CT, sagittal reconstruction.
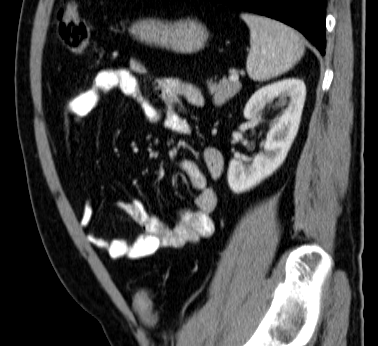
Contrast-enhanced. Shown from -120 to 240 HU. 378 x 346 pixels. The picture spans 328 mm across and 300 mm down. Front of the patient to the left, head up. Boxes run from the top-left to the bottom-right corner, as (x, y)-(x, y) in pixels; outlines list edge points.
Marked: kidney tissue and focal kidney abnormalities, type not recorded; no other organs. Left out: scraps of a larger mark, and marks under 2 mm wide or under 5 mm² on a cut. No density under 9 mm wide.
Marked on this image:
Left kidney tissue: outline (288, 78) (298, 78) (304, 81) (306, 87) (306, 99) (300, 117) (299, 128) (288, 154) (284, 162) (273, 173) (255, 187) (240, 193) (235, 193) (229, 187) (227, 175) (231, 160) (236, 159) (244, 163) (252, 164) (256, 157) (265, 151) (266, 140) (270, 127) (277, 120) (284, 109) (276, 106) (275, 103) (279, 100) (275, 99) (271, 104) (268, 104) (265, 107) (261, 116) (257, 118) (247, 118) (244, 116) (244, 107) (249, 101) (250, 97) (263, 86).
No focal abnormality is marked in the left kidney on this image.